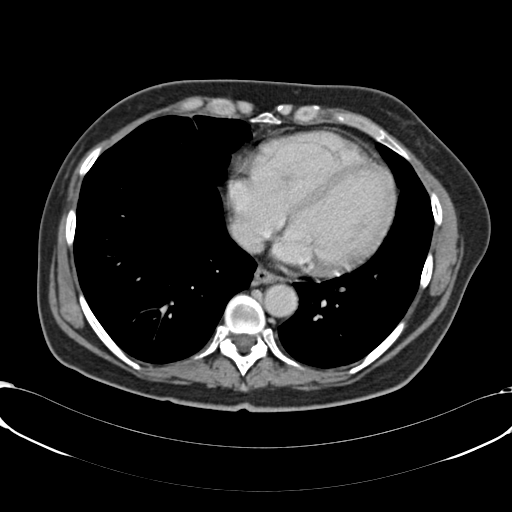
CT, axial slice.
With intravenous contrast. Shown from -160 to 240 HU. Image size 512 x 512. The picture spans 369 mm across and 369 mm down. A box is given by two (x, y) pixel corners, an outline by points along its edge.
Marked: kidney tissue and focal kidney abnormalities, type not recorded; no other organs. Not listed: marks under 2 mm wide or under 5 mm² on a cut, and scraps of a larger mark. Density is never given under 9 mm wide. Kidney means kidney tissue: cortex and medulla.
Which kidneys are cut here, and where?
This slice is about 8 cm above the level of the kidneys and shows no kidney.
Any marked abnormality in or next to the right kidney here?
No.
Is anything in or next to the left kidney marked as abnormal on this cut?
No.